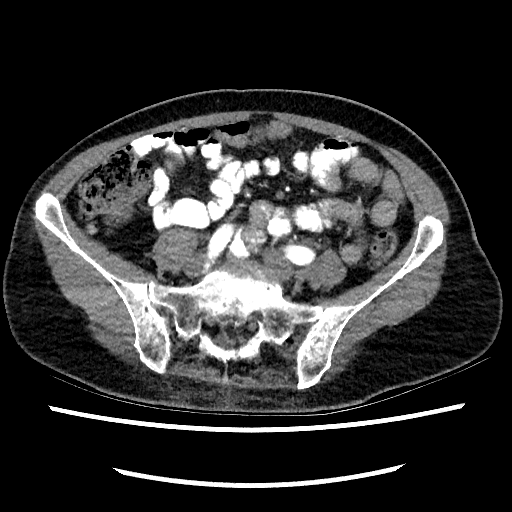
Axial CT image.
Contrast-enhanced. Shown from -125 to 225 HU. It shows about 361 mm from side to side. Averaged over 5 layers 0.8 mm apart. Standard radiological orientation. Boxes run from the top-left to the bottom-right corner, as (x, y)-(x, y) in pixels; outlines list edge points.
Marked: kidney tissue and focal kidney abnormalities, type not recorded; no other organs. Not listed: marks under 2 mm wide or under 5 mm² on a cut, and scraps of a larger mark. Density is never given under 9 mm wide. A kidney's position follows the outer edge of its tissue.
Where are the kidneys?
This slice is about 3 cm below the level of the kidneys and shows no kidney.
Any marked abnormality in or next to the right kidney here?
No.
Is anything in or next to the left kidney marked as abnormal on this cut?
No.